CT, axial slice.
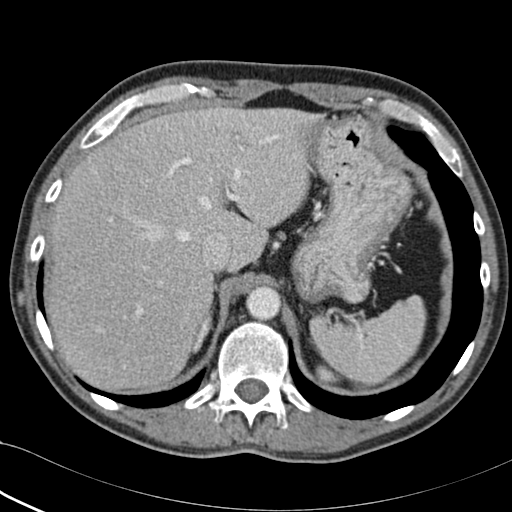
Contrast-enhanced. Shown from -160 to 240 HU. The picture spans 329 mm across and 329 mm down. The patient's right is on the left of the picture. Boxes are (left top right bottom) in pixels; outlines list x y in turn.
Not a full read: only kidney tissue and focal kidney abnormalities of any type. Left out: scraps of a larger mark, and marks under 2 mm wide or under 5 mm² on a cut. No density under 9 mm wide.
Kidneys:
The slice lies above the level of the kidney, by less than 3 cm; no kidney tissue is cut.